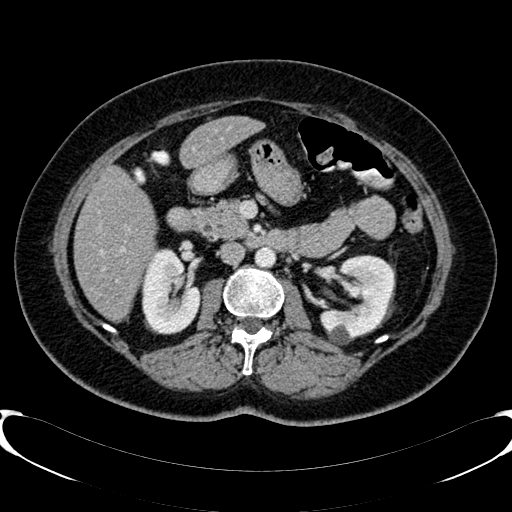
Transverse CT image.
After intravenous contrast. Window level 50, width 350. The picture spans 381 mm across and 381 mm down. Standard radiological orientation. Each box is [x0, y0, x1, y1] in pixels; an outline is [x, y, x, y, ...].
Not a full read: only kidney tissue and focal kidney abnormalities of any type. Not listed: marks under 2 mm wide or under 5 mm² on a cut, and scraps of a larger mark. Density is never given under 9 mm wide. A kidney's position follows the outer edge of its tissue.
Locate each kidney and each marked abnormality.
Right kidney tissue: outline [163, 250, 172, 251, 175, 254, 175, 256, 179, 259, 180, 264, 183, 266, 183, 273, 181, 274, 181, 276, 183, 277, 183, 286, 176, 290, 173, 289, 171, 294, 169, 295, 169, 297, 182, 297, 185, 290, 190, 286, 192, 288, 198, 289, 201, 296, 201, 303, 191, 323, 181, 331, 175, 332, 173, 334, 165, 334, 162, 332, 157, 332, 154, 329, 152, 329, 148, 322, 146, 321, 146, 315, 144, 310, 144, 289, 146, 273, 148, 272, 149, 265, 151, 264, 155, 254]. Left kidney tissue: outline [362, 256, 373, 256, 382, 259, 391, 267, 394, 274, 395, 284, 391, 293, 390, 300, 387, 304, 386, 313, 382, 321, 372, 331, 351, 341, 351, 336, 344, 325, 339, 325, 331, 331, 327, 331, 323, 325, 321, 316, 324, 311, 328, 310, 335, 310, 340, 312, 350, 311, 355, 309, 362, 302, 361, 299, 354, 297, 351, 293, 354, 281, 342, 273, 342, 264, 344, 262, 351, 258], cut through its interpolar region.
[{"finding": "lesion", "kidney": "left", "site": "posteromedial part", "size": "19 mm", "density": "attenuation near 15 HU, close to water in density", "location": "outline [341, 324, 345, 325, 347, 330, 351, 335, 351, 342, 347, 345, 338, 346, 329, 341, 327, 336, 327, 331, 328, 330, 330, 331, 336, 326]"}]